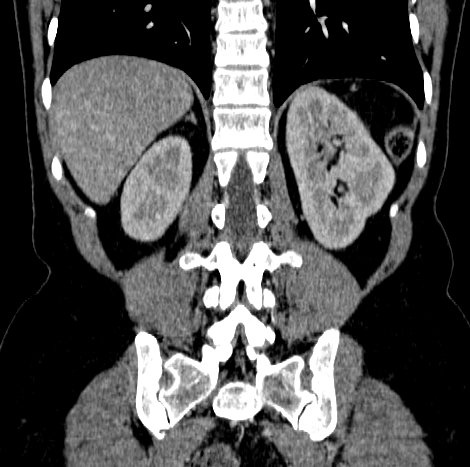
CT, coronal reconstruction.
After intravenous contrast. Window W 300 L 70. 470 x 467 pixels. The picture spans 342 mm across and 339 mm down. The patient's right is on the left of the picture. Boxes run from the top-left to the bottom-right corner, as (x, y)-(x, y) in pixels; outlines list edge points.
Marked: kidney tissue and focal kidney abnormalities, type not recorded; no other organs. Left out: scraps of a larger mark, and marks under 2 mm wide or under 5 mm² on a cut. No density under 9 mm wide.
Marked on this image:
Right kidney tissue: (118, 132)-(194, 244). Left kidney (284, 83)-(397, 252).
No abnormality is recorded in either kidney on this cut.